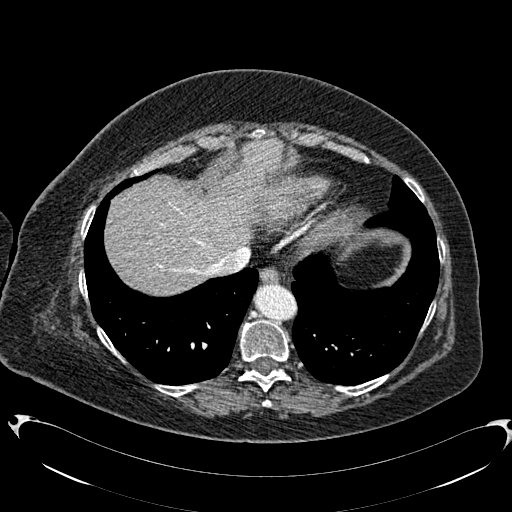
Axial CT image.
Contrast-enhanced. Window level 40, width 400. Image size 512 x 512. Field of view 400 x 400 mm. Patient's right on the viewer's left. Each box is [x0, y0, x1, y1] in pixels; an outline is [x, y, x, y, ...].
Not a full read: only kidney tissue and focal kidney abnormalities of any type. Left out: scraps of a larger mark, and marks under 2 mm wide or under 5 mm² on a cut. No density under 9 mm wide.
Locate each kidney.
No kidney is on this slice, which lies roughly 6 cm above the level of the kidneys.
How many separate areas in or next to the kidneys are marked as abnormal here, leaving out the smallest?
None.